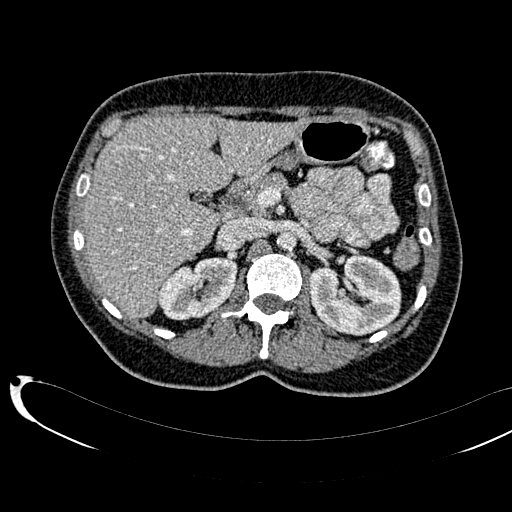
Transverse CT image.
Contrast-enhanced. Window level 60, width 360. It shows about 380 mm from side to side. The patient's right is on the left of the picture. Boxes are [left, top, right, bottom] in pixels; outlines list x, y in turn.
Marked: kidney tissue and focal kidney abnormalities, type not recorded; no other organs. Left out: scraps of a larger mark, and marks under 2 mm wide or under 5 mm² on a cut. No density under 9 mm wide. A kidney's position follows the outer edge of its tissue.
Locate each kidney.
Right kidney tissue: outline [212, 258, 228, 259, 228, 261, 233, 261, 237, 265, 235, 284, 227, 297, 218, 306, 203, 316, 194, 316, 186, 318, 186, 320, 178, 320, 168, 317, 164, 309, 160, 305, 161, 291, 164, 281, 183, 267, 188, 267, 192, 271, 193, 271, 198, 264, 205, 261, 206, 259], at the level of its upper pole. Left kidney tissue: outline [352, 256, 371, 257, 371, 259, 379, 261, 394, 273, 399, 284, 400, 304, 398, 315, 392, 321, 380, 327, 379, 329, 363, 335, 354, 335, 345, 332, 340, 332, 327, 324, 318, 315, 311, 296, 311, 281, 314, 271, 317, 269, 326, 268, 335, 272, 339, 280, 336, 286, 337, 288, 339, 290, 343, 287, 345, 289, 345, 295, 354, 303, 360, 305, 362, 308, 370, 306, 371, 300, 366, 291, 353, 283, 345, 276, 345, 266].
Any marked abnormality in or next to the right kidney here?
No. No abnormality is recorded in the right kidney on this cut.
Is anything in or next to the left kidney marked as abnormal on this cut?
No. No focal abnormality is marked in the left kidney on this image.